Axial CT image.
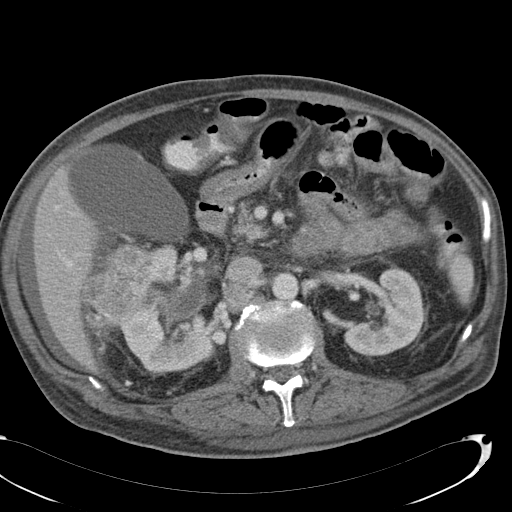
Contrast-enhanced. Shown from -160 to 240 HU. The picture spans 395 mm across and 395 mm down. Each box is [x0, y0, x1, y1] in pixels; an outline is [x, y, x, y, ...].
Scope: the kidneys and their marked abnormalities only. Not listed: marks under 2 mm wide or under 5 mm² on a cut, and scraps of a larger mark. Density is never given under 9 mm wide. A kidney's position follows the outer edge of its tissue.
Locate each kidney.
Right kidney tissue: outline [165, 246, 171, 246, 172, 248, 174, 248, 176, 250, 176, 256, 178, 257, 175, 264, 175, 279, 172, 281, 156, 283, 149, 294, 149, 301, 151, 303, 153, 301, 158, 302, 157, 317, 158, 322, 161, 325, 164, 343, 166, 345, 168, 345, 169, 343, 180, 343, 186, 340, 191, 334, 204, 332, 209, 336, 209, 339, 213, 343, 213, 354, 210, 356, 209, 359, 203, 360, 196, 366, 188, 369, 182, 369, 181, 371, 152, 372, 146, 369, 143, 363, 132, 353, 128, 346, 126, 337, 119, 328, 130, 318, 142, 311, 152, 275, 152, 266, 148, 255, 150, 255, 153, 251, 157, 249, 164, 248]. Left kidney [343, 266, 426, 357], at the level of its interpolar region.
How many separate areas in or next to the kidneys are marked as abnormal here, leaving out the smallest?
One.
The right kidney has a lesion of 72 x 48 mm, anterolateral part, outline [120, 244, 129, 244, 136, 246, 146, 252, 151, 261, 152, 276, 146, 296, 146, 301, 142, 312, 131, 318, 124, 325, 118, 327, 108, 327, 104, 330, 95, 330, 93, 317, 98, 313, 85, 300, 84, 289, 89, 279, 103, 269, 107, 262, 109, 253]; attenuation near 75 HU, darker than the nearby kidney tissue (about 105 HU).
The left kidney shows no marked lesion here.